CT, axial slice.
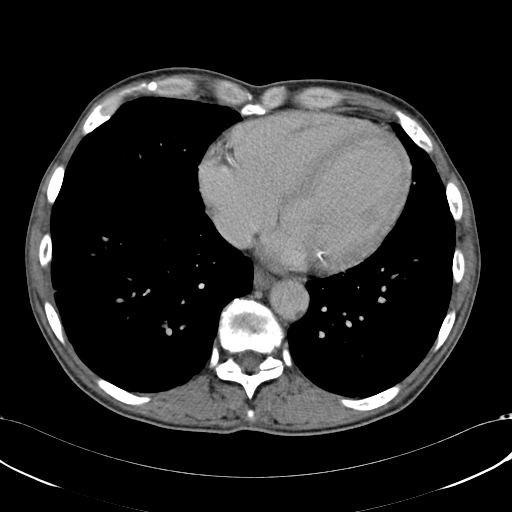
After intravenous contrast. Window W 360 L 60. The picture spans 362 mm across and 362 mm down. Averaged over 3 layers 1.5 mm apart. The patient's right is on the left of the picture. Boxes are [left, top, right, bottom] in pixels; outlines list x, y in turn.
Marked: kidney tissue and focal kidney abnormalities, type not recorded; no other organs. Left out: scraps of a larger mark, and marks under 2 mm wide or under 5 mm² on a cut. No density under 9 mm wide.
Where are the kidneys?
This slice is about 7 cm above the level of the kidneys and shows no kidney.
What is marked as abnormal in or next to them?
None.